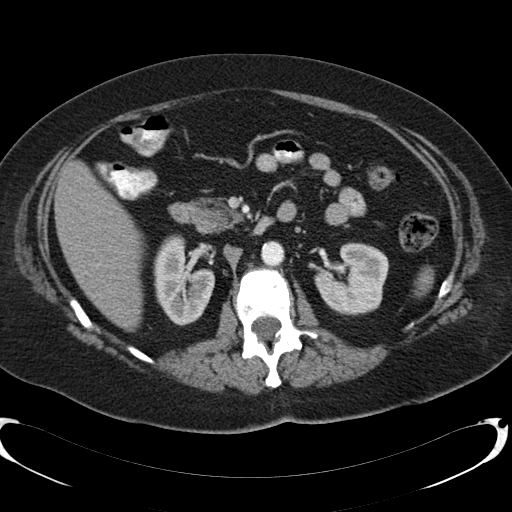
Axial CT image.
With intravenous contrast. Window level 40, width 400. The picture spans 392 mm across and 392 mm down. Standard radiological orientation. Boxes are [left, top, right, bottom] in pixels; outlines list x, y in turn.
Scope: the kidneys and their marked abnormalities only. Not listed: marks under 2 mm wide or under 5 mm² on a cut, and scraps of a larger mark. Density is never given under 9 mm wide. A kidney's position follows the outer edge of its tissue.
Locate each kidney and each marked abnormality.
Right kidney tissue: [153, 234, 217, 327]. The left renal parenchyma is at [313, 242, 390, 317]; the slice crosses its middle third.
No focal abnormality is marked in either kidney on this image.